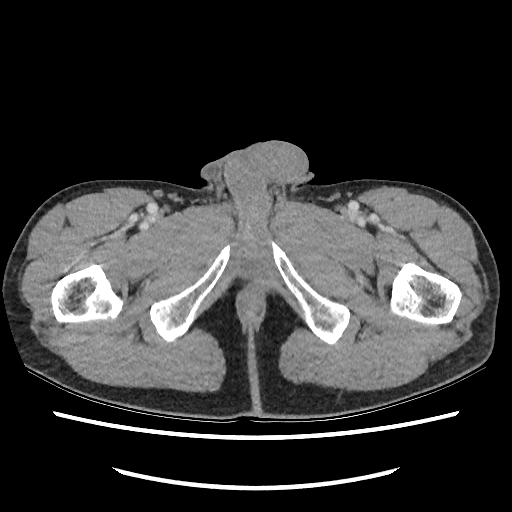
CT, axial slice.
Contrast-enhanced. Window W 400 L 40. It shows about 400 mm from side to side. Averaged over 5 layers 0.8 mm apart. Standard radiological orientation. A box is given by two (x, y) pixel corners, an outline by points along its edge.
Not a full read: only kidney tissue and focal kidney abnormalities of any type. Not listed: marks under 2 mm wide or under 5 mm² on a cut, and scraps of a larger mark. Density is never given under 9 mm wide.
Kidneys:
No kidney is on this slice, which lies roughly 25 cm below the level of the kidneys.